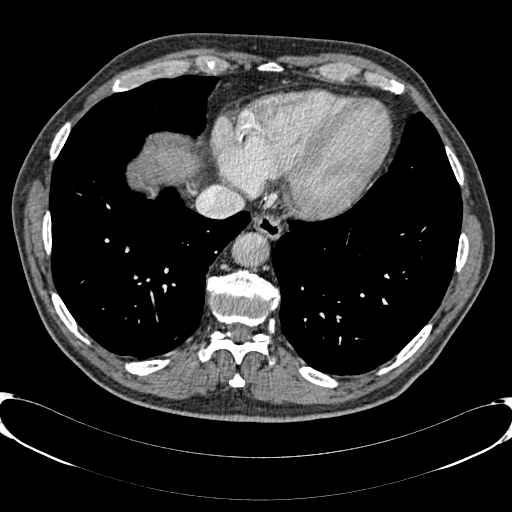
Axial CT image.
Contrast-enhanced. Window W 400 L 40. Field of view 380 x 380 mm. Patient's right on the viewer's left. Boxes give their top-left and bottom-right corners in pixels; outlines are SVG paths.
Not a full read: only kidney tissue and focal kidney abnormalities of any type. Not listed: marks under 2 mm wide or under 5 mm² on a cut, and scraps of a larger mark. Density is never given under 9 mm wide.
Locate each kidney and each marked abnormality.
This slice is about 6 cm above the level of the kidneys and shows no kidney.